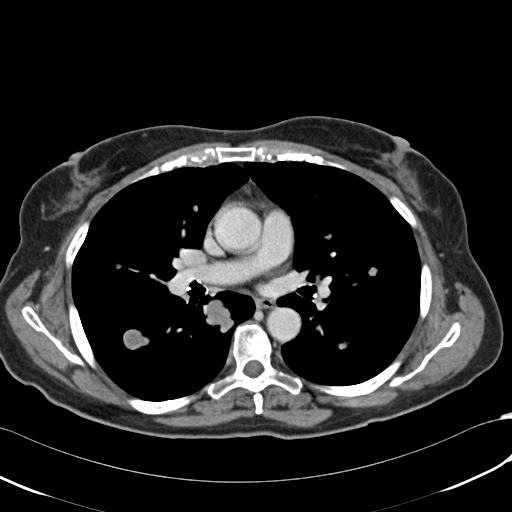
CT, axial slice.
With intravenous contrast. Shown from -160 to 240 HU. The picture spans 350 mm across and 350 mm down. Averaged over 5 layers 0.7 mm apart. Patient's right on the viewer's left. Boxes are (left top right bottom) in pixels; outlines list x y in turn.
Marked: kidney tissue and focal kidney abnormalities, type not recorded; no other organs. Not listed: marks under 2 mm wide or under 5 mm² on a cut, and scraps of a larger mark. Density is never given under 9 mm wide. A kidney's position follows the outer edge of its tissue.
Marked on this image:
The slice lies above the level of the kidneys, by about 15 cm; no kidney tissue is cut.